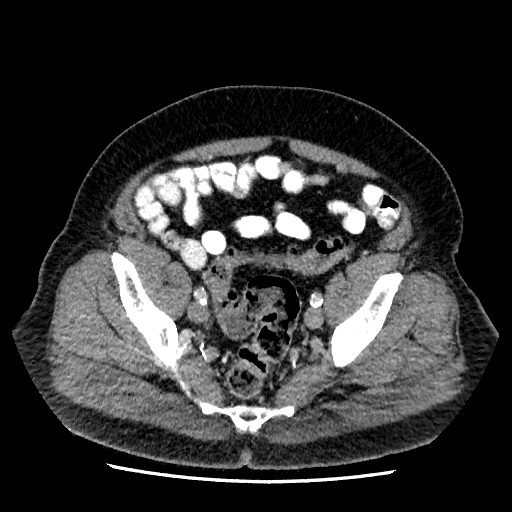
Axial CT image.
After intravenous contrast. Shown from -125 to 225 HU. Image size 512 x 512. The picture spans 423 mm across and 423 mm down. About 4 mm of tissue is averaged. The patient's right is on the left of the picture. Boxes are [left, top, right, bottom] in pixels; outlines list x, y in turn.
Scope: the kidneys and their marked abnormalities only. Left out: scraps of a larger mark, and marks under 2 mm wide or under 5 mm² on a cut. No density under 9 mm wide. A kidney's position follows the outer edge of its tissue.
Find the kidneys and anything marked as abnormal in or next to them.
The slice lies below the level of the kidneys, by about 9 cm; no kidney tissue is cut.